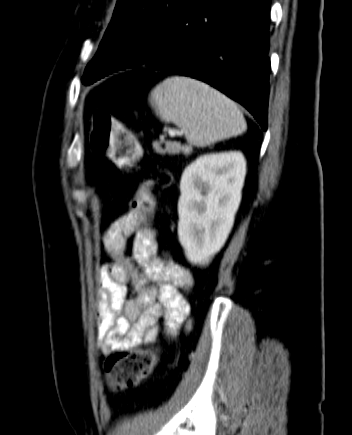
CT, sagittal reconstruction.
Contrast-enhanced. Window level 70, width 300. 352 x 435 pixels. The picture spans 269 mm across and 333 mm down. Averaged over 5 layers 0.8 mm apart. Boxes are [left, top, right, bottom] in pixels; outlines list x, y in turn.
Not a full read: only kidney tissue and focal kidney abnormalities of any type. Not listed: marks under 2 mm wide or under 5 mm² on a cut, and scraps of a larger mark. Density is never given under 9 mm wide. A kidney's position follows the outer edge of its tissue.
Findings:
Left kidney [176, 150, 249, 268].
No lesion is recorded in the left kidney on this cut.